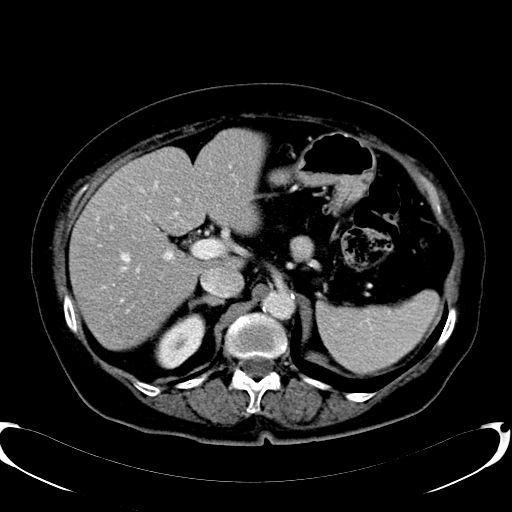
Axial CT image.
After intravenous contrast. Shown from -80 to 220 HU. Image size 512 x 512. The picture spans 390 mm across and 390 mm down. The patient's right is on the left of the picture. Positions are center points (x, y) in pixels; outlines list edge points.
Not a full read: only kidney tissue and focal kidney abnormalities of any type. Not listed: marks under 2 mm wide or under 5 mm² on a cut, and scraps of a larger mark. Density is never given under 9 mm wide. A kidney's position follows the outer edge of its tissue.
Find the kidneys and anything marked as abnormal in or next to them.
Right kidney tissue: outline (190, 316) (198, 316) (203, 323) (203, 333) (200, 347) (192, 356) (187, 358) (179, 366) (176, 366) (175, 368) (165, 368) (160, 364) (158, 358) (158, 348) (160, 340) (163, 338) (165, 333) (174, 327) (176, 324) (178, 324) (182, 320) (189, 318), at the level of its upper third. No left kidney on this image.
No focal lesion is recorded in the right kidney on this cut.